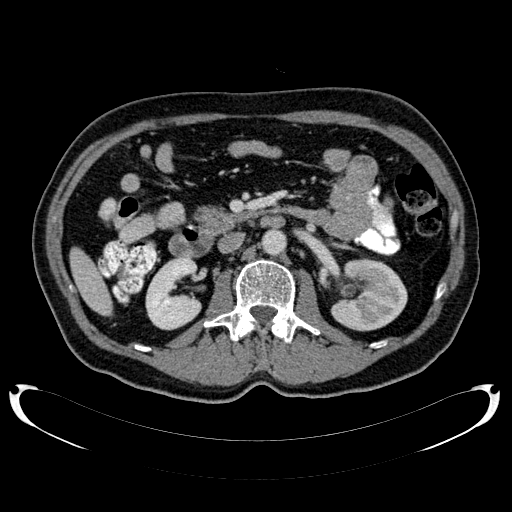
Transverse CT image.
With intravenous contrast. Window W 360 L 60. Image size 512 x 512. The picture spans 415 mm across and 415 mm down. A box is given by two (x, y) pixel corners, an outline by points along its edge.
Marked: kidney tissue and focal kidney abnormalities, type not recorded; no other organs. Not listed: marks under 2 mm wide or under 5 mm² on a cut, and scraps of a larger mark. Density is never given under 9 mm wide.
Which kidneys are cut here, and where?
Right kidney tissue: outline (177, 258) (187, 258) (191, 260) (196, 264) (197, 270) (189, 276) (177, 278) (177, 281) (171, 286) (171, 291) (175, 295) (181, 297) (199, 300) (201, 303) (201, 309) (199, 313) (188, 323) (181, 327) (178, 327) (177, 329) (165, 330) (157, 326) (151, 320) (145, 305) (145, 297) (148, 288) (151, 285) (158, 271) (164, 265) (173, 259); the slice crosses its middle third. Left kidney tissue: outline (361, 259) (376, 260) (377, 262) (381, 262) (389, 266) (391, 269) (395, 271) (398, 277) (401, 279) (403, 285) (406, 287) (406, 290) (408, 292) (408, 301) (400, 315) (394, 321) (387, 324) (386, 326) (373, 331) (358, 331) (344, 326) (343, 324) (338, 322) (331, 314) (331, 308) (334, 303) (339, 301) (348, 302) (356, 300) (361, 291) (365, 288) (364, 281) (358, 279) (349, 279) (344, 271) (344, 266) (348, 262) (351, 262) (352, 260), cut through its middle third.
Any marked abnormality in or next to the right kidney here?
None to list on this cut.
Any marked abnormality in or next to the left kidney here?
None to list on this cut.